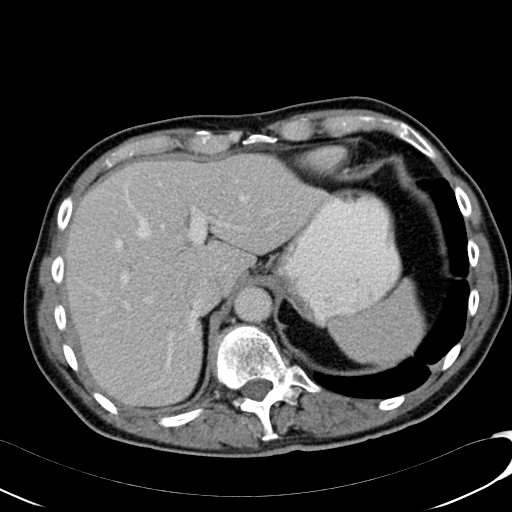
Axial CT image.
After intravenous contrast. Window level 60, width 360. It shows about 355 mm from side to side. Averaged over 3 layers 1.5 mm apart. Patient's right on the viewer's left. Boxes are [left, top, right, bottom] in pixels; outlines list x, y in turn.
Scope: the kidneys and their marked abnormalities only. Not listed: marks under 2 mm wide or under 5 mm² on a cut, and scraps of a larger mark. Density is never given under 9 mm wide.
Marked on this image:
No kidney is on this slice, which lies less than 3 cm above the level of the kidneys.